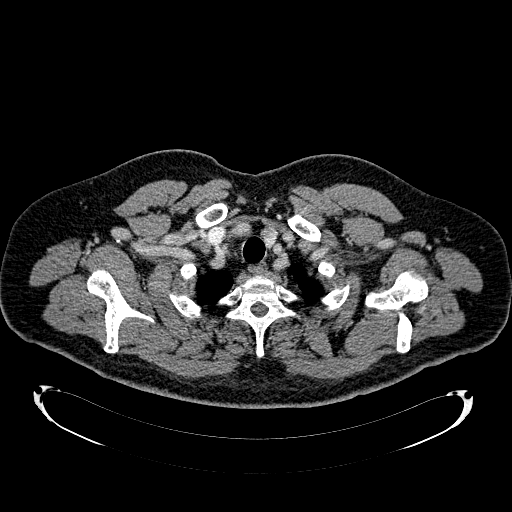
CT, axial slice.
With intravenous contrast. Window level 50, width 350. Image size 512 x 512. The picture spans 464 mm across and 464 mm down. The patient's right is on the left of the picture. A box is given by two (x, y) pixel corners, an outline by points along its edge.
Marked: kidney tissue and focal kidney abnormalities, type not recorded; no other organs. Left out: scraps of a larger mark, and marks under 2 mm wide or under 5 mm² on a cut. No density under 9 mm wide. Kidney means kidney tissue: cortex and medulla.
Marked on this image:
The slice lies above the level of the kidneys, by roughly 27 cm; no kidney tissue is cut.